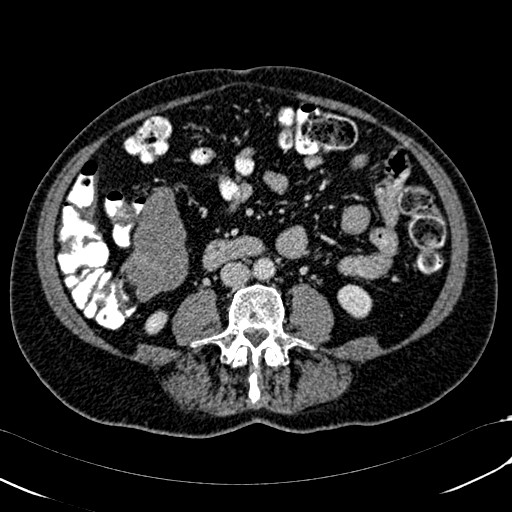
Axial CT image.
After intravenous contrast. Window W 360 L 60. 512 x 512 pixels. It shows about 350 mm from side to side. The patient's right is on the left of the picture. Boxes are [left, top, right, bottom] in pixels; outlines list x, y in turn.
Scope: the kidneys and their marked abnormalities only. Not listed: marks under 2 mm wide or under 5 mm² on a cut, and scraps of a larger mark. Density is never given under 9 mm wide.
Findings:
The right renal parenchyma is at [144, 308, 170, 335], cut through its lower pole. Left kidney [336, 283, 373, 319]; the slice crosses its lower pole.
No focal abnormality is recorded in either kidney on this cut.